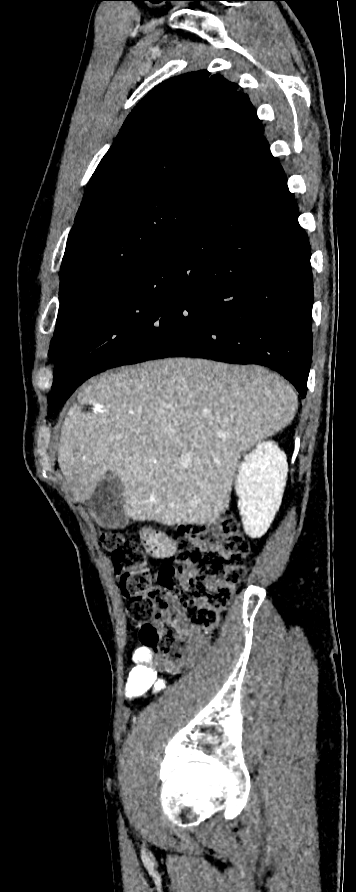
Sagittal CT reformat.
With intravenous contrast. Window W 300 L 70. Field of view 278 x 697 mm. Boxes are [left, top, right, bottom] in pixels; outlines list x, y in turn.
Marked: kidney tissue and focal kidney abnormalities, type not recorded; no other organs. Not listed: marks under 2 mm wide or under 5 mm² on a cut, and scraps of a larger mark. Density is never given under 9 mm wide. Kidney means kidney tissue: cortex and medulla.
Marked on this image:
The right renal parenchyma is at [235, 443, 290, 539].
No focal abnormality is marked in the right kidney on this image.